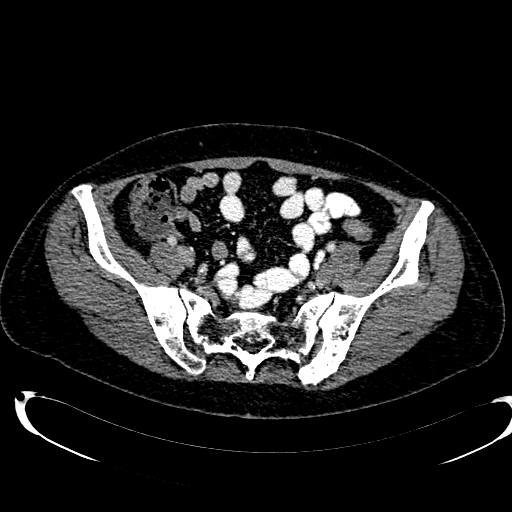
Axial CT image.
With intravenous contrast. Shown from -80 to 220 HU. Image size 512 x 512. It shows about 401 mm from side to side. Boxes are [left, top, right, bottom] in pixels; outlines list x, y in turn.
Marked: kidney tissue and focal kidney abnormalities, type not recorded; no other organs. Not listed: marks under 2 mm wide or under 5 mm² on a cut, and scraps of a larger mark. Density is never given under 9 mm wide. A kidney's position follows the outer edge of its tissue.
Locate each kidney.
This slice is roughly 6 cm below the level of the kidneys and shows no kidney.
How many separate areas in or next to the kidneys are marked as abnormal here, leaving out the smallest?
None.